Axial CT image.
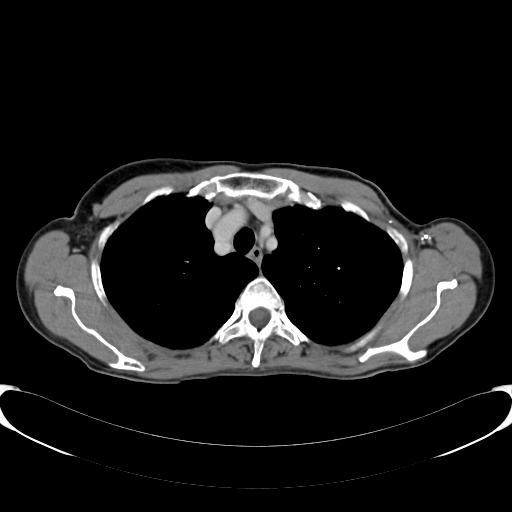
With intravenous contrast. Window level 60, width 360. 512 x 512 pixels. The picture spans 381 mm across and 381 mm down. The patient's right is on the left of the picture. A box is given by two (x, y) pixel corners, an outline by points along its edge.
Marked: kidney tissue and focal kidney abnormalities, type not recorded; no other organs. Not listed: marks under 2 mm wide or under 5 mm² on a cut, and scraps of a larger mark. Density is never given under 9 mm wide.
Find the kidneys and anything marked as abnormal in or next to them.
No kidney is on this slice, which lies about 20 cm above the level of the kidneys.